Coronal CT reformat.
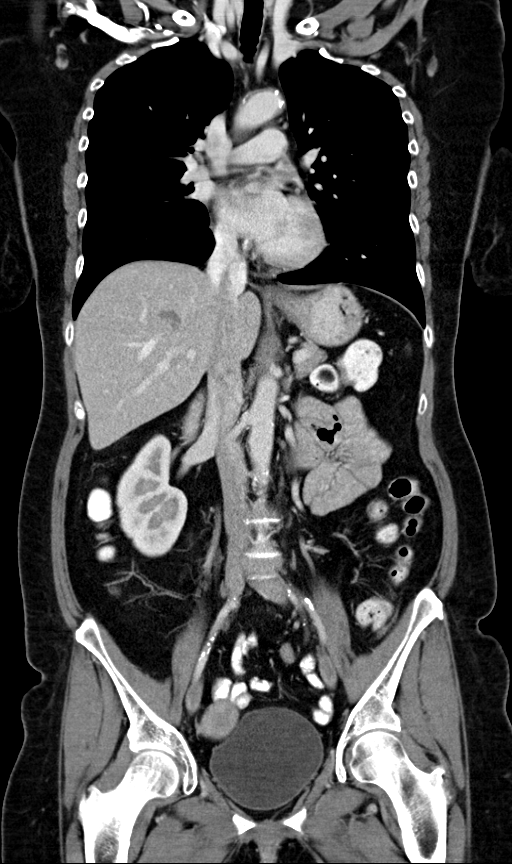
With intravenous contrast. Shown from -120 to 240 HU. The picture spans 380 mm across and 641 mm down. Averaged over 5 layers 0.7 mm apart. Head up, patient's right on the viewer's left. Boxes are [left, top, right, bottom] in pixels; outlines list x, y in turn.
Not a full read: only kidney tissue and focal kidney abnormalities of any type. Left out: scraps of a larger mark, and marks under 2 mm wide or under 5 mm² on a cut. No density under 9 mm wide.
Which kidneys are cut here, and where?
Right kidney [113, 433, 190, 560]. No left kidney on this image.
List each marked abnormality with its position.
The right kidney shows no marked focal lesion here.